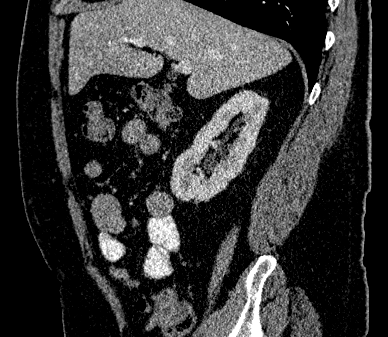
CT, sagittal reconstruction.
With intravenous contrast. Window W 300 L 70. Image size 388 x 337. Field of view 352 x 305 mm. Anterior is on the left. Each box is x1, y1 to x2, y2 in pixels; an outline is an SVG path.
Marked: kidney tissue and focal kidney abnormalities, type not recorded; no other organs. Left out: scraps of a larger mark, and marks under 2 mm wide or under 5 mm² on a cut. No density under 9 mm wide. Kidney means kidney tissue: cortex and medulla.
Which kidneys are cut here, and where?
Right kidney tissue: x1=170 y1=88 x2=271 y2=205.
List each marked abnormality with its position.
No lesion is recorded in the right kidney on this cut.